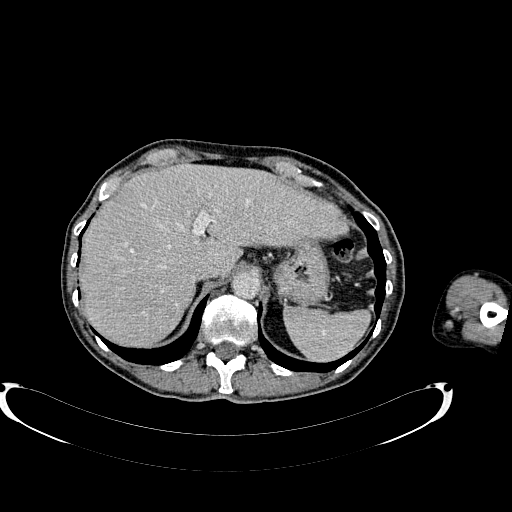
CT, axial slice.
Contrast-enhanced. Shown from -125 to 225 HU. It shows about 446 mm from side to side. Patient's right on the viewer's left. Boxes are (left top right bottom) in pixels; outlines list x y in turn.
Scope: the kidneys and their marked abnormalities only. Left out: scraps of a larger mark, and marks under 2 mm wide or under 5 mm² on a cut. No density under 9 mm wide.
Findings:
This slice is less than 3 cm above the level of the kidneys and shows no kidney.